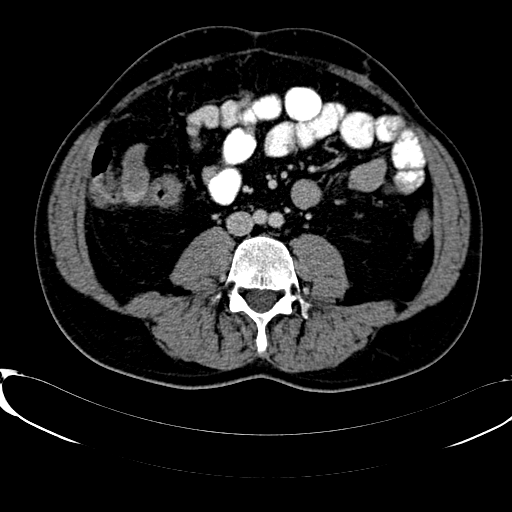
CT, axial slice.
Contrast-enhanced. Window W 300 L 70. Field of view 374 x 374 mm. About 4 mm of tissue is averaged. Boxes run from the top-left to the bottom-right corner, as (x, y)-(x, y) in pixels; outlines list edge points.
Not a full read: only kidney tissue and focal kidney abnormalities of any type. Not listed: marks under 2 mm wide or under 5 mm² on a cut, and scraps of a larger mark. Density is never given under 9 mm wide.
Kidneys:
This slice is less than 3 cm below the level of the kidneys and shows no kidney.